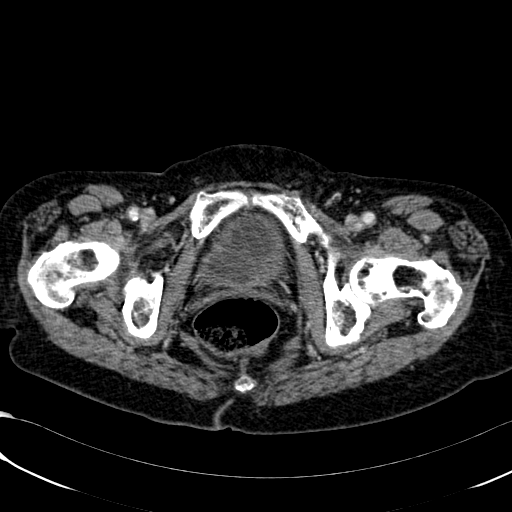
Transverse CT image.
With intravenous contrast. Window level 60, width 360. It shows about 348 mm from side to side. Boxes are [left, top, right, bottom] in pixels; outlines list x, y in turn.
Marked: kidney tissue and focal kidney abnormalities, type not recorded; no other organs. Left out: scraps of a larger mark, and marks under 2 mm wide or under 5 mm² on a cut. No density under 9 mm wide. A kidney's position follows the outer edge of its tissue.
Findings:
No kidney is on this slice, which lies roughly 17 cm below the level of the kidneys.